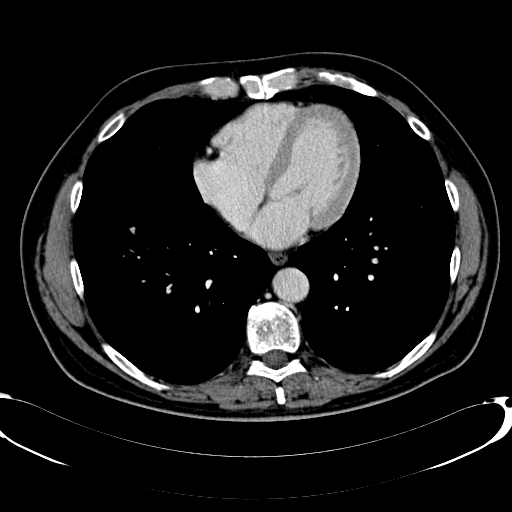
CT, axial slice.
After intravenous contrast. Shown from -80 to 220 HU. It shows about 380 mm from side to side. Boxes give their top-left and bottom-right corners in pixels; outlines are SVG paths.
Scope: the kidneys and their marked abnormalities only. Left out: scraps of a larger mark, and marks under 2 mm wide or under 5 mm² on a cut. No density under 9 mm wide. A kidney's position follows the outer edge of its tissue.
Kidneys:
No kidney is on this slice, which lies roughly 6 cm above the level of the kidneys.